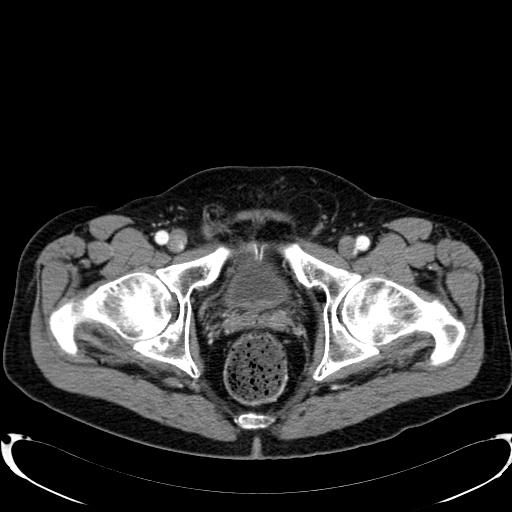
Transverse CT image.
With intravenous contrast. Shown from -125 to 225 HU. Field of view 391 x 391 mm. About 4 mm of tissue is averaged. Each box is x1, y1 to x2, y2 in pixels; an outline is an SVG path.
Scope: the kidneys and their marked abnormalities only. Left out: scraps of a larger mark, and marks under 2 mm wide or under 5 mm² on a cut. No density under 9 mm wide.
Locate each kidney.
No kidney is on this slice, which lies about 17 cm below the level of the kidney.
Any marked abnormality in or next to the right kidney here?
No.
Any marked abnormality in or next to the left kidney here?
No.